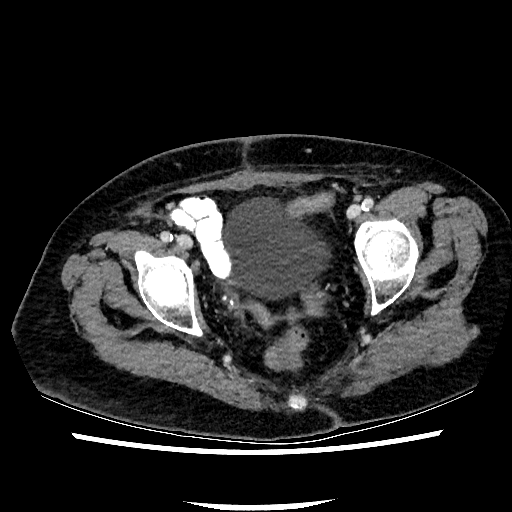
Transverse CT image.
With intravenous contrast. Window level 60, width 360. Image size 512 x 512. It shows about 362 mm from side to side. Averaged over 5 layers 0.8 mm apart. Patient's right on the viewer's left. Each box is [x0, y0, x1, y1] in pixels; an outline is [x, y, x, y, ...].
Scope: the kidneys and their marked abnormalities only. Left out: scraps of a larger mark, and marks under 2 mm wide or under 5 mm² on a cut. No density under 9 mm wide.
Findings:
This slice is about 14 cm below the level of the kidneys and shows no kidney.